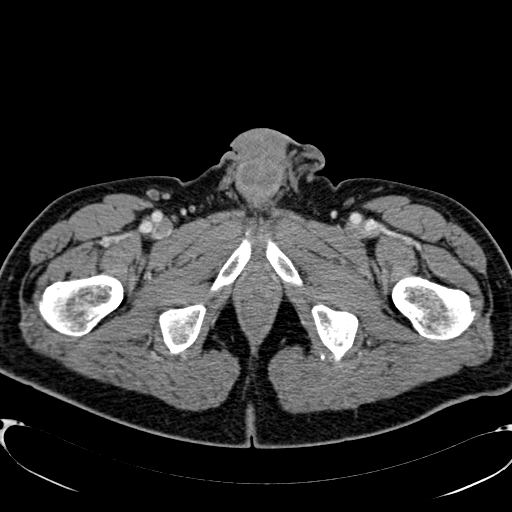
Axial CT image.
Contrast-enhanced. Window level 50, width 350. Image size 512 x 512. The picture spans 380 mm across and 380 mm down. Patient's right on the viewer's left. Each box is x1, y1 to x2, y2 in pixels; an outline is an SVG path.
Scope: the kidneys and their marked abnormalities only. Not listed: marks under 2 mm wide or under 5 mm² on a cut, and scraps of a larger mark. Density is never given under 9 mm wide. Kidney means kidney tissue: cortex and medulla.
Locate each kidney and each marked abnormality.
This slice is roughly 22 cm below the level of the kidney and shows no kidney.